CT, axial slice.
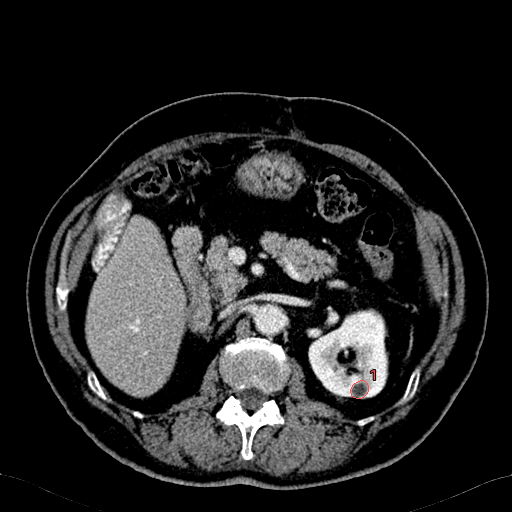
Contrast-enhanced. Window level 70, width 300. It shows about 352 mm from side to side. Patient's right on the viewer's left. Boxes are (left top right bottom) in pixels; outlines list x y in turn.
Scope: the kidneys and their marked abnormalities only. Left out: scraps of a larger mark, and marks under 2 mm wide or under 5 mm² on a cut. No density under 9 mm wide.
The right renal fossa holds no kidney. Left kidney tissue: outline (361 310 376 311 383 318 386 324 384 334 384 349 387 357 386 380 380 389 383 391 379 391 375 396 367 399 361 398 367 391 367 386 363 382 361 382 354 386 352 390 353 397 342 397 330 391 323 384 315 372 313 372 308 357 308 351 310 347 316 341 339 329 343 325 344 321 348 316 356 311).
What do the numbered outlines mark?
1. Focal lesion of the left kidney, posterior part, 12 mm, mean about 0 HU, close to water in density.